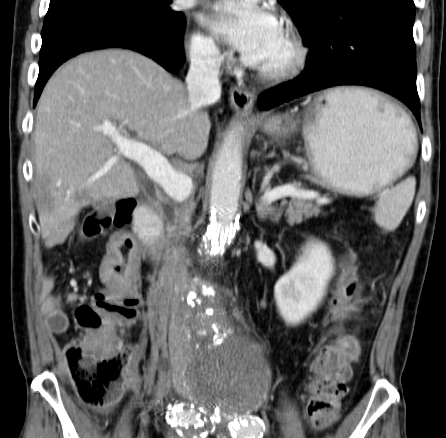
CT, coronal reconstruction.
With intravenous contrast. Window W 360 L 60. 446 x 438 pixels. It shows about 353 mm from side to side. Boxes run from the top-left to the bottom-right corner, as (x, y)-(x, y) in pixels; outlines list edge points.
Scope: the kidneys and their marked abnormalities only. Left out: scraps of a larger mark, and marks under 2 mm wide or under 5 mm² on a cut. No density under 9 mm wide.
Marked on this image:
No right kidney on this image. Left kidney (272, 241)-(336, 327).
No focal abnormality is marked in the left kidney on this image.